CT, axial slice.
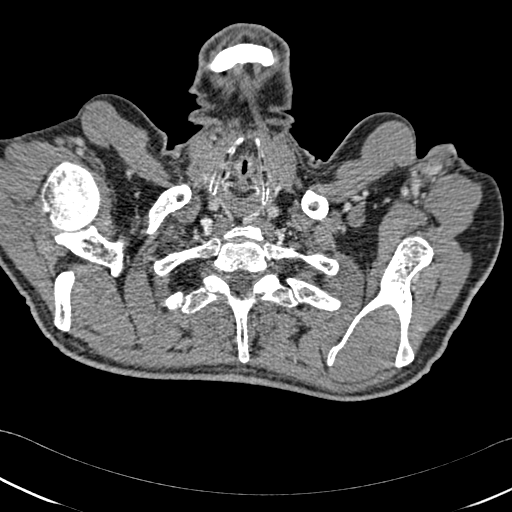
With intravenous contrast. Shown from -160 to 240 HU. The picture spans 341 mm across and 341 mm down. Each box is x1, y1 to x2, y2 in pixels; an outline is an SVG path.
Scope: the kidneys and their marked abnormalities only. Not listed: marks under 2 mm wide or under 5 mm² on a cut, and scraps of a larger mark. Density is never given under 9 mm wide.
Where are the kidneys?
No kidney is on this slice, which lies about 26 cm above the level of the kidneys.
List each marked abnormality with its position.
None.